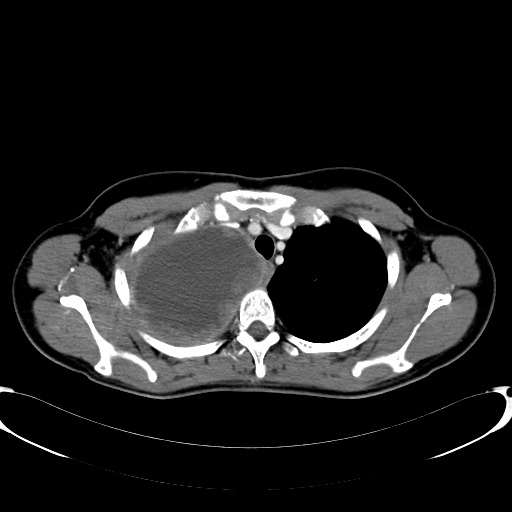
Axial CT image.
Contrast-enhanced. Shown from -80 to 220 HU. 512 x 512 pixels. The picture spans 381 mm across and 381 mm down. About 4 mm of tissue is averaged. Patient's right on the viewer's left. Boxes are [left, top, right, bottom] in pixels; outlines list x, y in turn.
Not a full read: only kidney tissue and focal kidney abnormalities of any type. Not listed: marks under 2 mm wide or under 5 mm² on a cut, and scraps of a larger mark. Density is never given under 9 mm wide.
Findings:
No kidney is on this slice, which lies about 21 cm above the level of the kidneys.